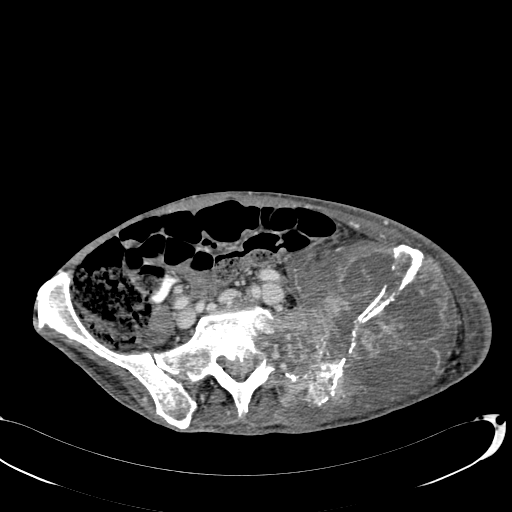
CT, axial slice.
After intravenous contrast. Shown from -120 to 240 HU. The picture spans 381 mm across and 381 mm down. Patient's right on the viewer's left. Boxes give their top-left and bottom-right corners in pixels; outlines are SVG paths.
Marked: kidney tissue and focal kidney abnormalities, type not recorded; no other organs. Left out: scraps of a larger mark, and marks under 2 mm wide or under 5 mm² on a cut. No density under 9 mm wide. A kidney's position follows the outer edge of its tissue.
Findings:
The slice lies below the level of the kidney, by about 3 cm; no kidney tissue is cut.